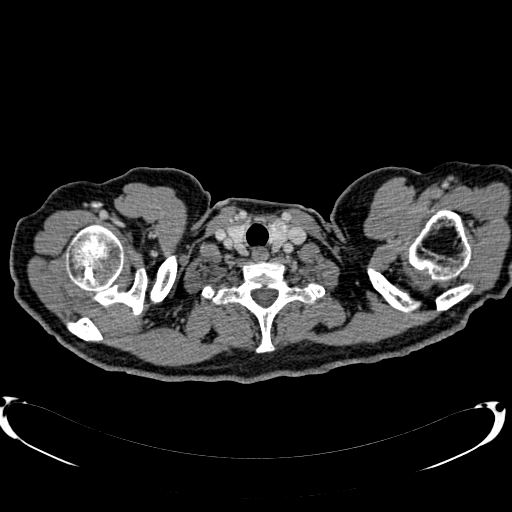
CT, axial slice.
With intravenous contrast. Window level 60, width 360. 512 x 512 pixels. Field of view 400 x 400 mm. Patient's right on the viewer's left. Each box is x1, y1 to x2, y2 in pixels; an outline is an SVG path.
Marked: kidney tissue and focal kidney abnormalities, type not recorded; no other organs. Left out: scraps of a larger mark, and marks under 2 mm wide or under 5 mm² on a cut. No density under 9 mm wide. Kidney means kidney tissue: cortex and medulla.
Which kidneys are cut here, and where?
This slice is roughly 25 cm above the level of the kidneys and shows no kidney.
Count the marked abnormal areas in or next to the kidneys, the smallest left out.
None.